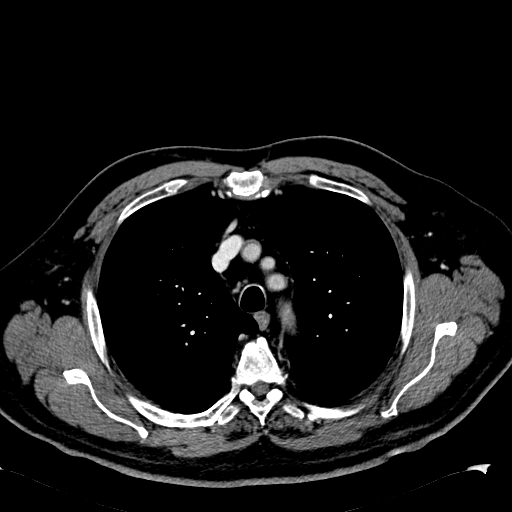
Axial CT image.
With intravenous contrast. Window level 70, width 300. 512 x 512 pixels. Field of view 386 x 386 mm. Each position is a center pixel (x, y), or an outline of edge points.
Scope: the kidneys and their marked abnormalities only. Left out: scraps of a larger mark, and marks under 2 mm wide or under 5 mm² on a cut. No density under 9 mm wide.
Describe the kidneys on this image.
This slice is roughly 24 cm above the level of the kidney and shows no kidney.